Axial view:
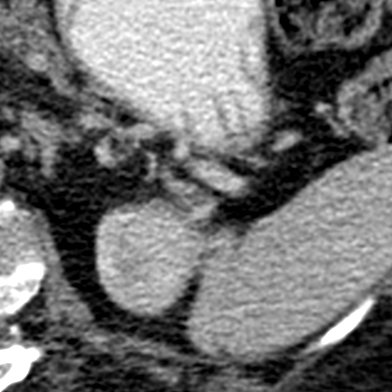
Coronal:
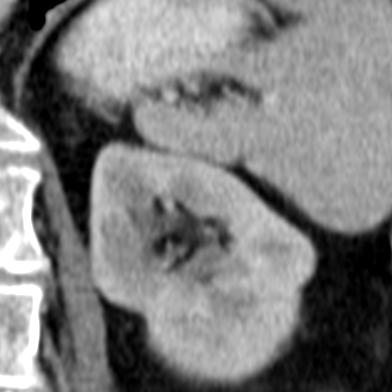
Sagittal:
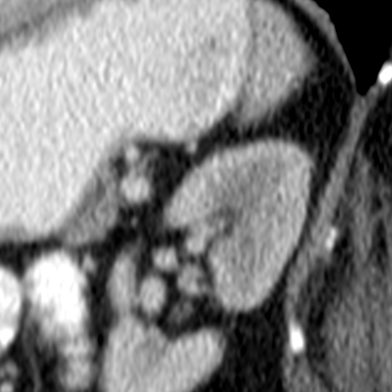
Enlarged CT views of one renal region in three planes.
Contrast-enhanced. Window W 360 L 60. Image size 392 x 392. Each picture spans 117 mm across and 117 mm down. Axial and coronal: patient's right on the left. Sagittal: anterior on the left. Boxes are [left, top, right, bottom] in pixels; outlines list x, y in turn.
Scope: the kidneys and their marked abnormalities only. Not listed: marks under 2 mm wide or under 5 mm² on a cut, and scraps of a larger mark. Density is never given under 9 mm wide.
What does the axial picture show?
The left renal parenchyma is at [94, 204, 198, 314], at the level of its upper pole.
The left kidney shows no marked lesion here.
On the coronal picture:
Left kidney tissue: [85, 141, 320, 386].
The left kidney shows no marked lesion here.
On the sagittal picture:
Left kidney tissue: in two parts, outline [129, 253, 133, 256, 134, 283, 130, 299, 130, 309, 142, 326, 153, 337, 167, 344, 171, 344, 199, 329, 208, 328, 214, 330, 220, 340, 221, 361, 219, 365, 215, 371, 189, 391, 102, 391, 109, 339, 118, 316, 118, 310, 114, 305, 109, 284, 122, 256] and outline [278, 137, 288, 138, 292, 142, 297, 143, 312, 164, 308, 181, 308, 196, 302, 211, 303, 220, 299, 236, 292, 247, 292, 256, 275, 285, 258, 307, 237, 311, 225, 306, 216, 286, 209, 257, 215, 243, 203, 234, 187, 227, 170, 226, 166, 210, 174, 194, 193, 170, 214, 154, 228, 152, 233, 148, 246, 147, 260, 140].
No focal abnormality is marked in the left kidney on this image.